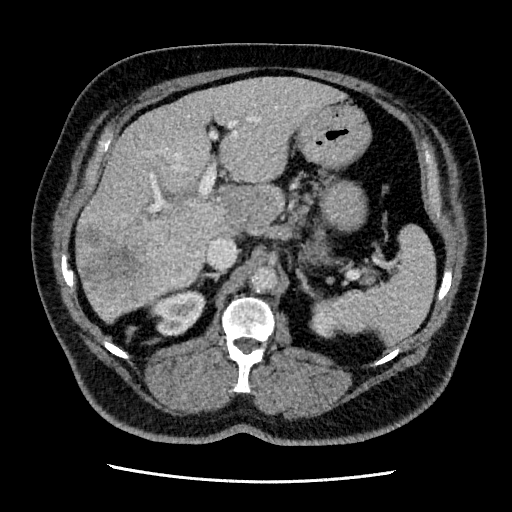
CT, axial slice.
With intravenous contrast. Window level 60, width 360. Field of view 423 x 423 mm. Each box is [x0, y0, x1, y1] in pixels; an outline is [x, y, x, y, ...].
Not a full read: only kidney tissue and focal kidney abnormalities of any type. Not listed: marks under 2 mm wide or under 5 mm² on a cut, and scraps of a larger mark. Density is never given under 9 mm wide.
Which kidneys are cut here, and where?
Right kidney tissue: outline [180, 293, 198, 293, 203, 297, 204, 306, 200, 317, 184, 333, 170, 336, 163, 335, 158, 330, 157, 326, 160, 321, 160, 319, 151, 313, 151, 307, 161, 300, 170, 298], cut through its upper pole. Left kidney tissue: outline [316, 307, 322, 308, 326, 316, 332, 321, 332, 325, 334, 328, 334, 335, 331, 336, 330, 338, 326, 338, 325, 336, 317, 334, 312, 329, 312, 320, 313, 319, 312, 313], cut through its upper pole.
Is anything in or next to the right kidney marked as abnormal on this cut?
No. No focal abnormality is marked in the right kidney on this image.
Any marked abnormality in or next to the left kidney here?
No. No focal abnormality is recorded in the left kidney on this cut.